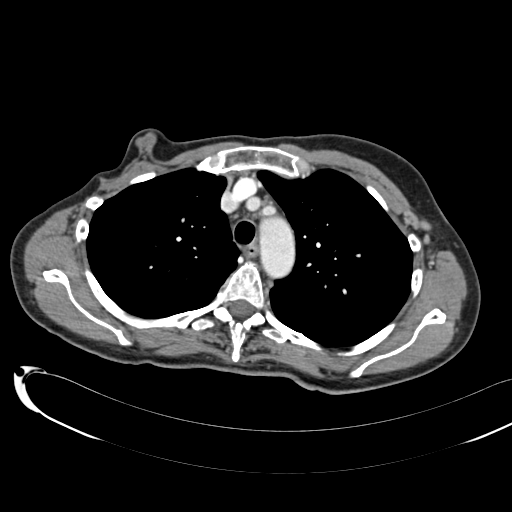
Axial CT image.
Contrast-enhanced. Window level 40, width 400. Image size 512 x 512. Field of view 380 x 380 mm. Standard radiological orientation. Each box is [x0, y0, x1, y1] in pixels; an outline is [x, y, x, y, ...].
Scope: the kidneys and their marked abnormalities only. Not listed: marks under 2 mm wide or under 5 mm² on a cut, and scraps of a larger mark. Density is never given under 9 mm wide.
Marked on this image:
This slice is about 17 cm above the level of the kidneys and shows no kidney.